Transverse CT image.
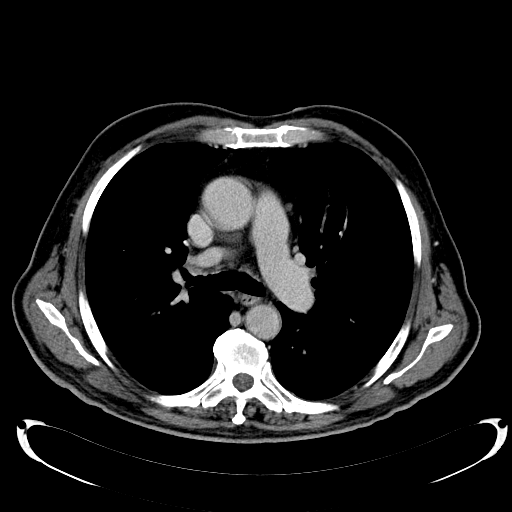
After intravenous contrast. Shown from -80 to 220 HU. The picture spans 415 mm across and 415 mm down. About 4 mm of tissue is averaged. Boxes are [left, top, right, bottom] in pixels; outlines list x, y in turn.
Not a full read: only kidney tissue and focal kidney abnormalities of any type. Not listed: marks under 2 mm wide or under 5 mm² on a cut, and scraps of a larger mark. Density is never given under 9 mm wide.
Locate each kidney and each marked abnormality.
The slice lies above the level of the kidneys, by about 20 cm; no kidney tissue is cut.